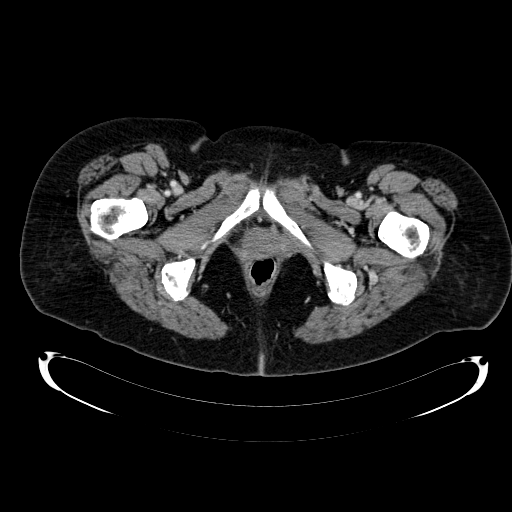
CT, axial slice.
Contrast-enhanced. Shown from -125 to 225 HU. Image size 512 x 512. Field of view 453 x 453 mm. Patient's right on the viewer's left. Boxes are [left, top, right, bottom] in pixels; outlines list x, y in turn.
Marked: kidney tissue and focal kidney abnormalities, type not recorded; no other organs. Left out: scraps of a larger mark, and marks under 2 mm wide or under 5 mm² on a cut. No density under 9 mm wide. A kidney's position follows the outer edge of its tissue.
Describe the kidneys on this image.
No kidney is on this slice, which lies roughly 20 cm below the level of the kidneys.